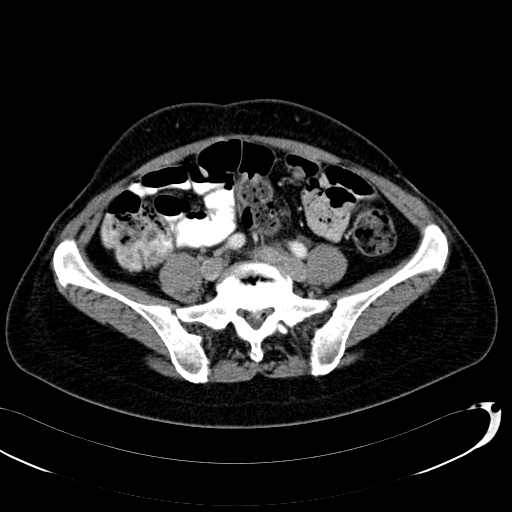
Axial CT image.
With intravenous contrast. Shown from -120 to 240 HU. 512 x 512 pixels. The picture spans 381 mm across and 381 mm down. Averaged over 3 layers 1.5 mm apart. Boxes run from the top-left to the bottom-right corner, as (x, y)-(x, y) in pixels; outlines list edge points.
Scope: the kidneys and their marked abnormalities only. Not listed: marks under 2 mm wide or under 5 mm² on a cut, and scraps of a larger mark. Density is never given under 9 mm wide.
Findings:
This slice is roughly 5 cm below the level of the kidneys and shows no kidney.